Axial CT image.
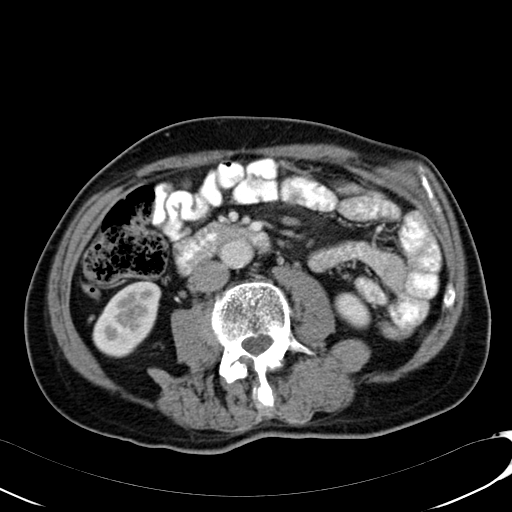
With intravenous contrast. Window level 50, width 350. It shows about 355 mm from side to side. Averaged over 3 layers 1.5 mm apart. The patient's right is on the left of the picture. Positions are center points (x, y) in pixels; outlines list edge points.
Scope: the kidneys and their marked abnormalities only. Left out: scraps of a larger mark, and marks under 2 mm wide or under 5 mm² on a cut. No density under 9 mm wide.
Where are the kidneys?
Right kidney tissue: outline (140, 282) (153, 283) (160, 288) (161, 297) (156, 309) (153, 328) (147, 336) (136, 343) (125, 354) (109, 355) (100, 350) (96, 344) (94, 337) (96, 324) (105, 312) (106, 306) (117, 294) (122, 290) (133, 285) (131, 284), cut through its lower third. Left kidney tissue: outline (344, 294) (353, 295) (366, 309) (369, 316) (369, 321) (365, 326) (353, 325) (347, 321) (340, 314) (338, 309) (339, 298) (341, 295), cut through its lower third.
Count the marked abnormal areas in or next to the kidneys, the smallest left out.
None.
No focal lesion is recorded in either kidney on this cut.